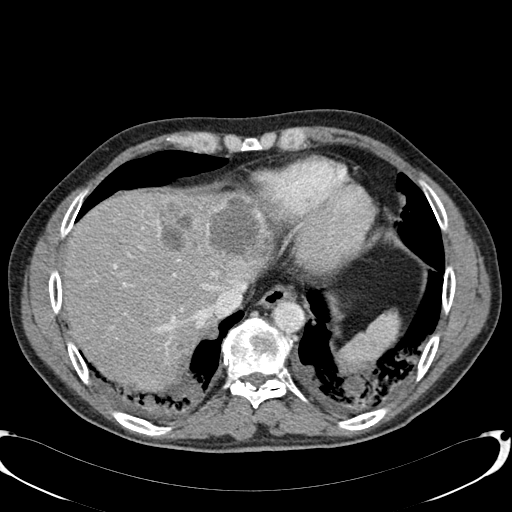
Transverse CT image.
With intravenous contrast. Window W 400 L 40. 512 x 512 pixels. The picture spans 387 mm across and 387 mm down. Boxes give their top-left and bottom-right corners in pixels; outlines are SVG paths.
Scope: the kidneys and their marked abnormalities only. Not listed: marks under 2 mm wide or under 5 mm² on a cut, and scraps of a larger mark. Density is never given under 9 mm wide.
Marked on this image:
This slice is about 5 cm above the level of the kidney and shows no kidney.